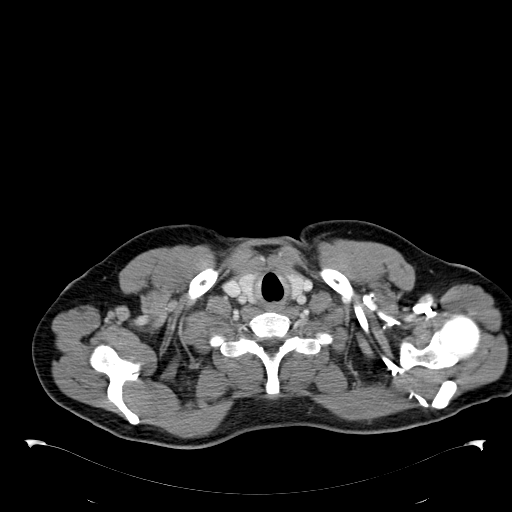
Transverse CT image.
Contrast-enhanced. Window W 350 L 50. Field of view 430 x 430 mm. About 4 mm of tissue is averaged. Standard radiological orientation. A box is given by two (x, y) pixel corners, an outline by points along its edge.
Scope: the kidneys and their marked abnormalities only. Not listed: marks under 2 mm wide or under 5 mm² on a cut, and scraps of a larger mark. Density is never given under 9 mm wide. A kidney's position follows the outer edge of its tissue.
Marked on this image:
No kidney is on this slice, which lies roughly 27 cm above the level of the kidneys.